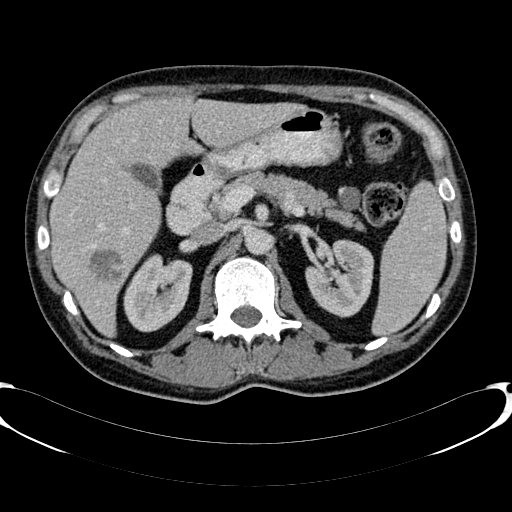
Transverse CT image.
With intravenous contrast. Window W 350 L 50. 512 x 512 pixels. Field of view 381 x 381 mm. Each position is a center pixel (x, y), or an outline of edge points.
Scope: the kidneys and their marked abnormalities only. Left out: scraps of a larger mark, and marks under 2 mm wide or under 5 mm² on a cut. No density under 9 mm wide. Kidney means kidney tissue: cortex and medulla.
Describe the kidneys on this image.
Right kidney tissue: outline (153, 255) (160, 255) (163, 259) (163, 264) (165, 266) (167, 265) (169, 262) (173, 261) (188, 262) (193, 268) (193, 274) (190, 282) (187, 301) (185, 302) (183, 309) (163, 327) (156, 329) (152, 332) (143, 332) (134, 327) (130, 323) (128, 315) (126, 314) (125, 310) (125, 296) (126, 290) (128, 289) (134, 275) (140, 269) (140, 267). Left kidney tissue: outline (338, 240) (349, 240) (352, 242) (359, 243) (360, 245) (366, 247) (374, 258) (374, 270) (370, 296) (368, 297) (364, 305) (361, 307) (359, 312) (354, 314) (353, 316) (348, 317) (337, 316) (336, 314) (333, 314) (321, 308) (314, 300) (312, 294) (310, 293) (308, 283) (306, 282) (305, 277) (305, 271) (309, 266) (317, 267) (318, 269) (323, 269) (324, 272) (331, 278) (332, 285) (336, 288) (337, 287) (336, 281) (339, 279) (340, 275) (342, 275) (347, 270) (344, 267) (339, 266) (335, 256) (333, 255) (333, 243), cut through its interpolar region.
No focal lesion is recorded in either kidney on this cut.